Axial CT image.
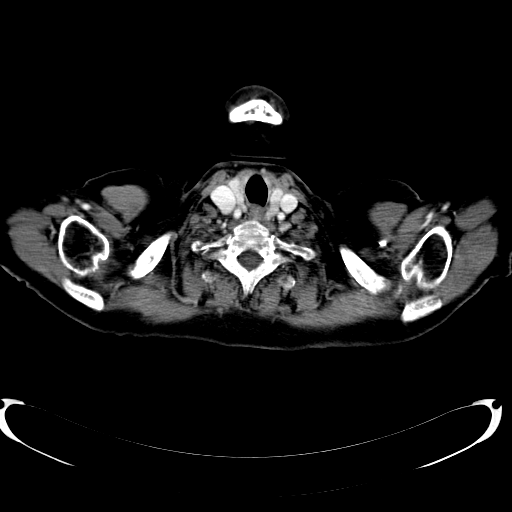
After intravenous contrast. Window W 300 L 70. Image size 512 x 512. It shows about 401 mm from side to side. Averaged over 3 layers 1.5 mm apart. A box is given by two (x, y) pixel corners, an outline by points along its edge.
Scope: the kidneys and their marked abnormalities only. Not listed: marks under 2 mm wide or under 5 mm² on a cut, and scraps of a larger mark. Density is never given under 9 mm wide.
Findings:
No kidney is on this slice, which lies roughly 24 cm above the level of the kidneys.